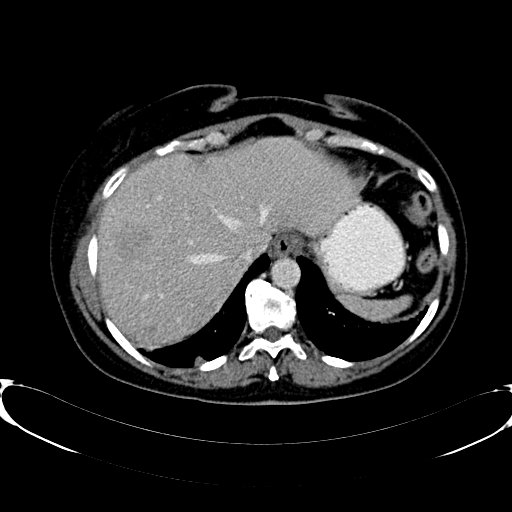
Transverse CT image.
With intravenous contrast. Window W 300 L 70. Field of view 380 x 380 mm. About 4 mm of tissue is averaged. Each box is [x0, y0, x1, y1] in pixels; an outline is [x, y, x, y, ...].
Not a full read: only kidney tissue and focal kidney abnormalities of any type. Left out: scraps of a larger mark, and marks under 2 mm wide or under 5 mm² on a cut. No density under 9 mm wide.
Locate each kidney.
This slice is roughly 3 cm above the level of the kidneys and shows no kidney.
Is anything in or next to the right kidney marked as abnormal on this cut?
No.
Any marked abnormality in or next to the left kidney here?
No.